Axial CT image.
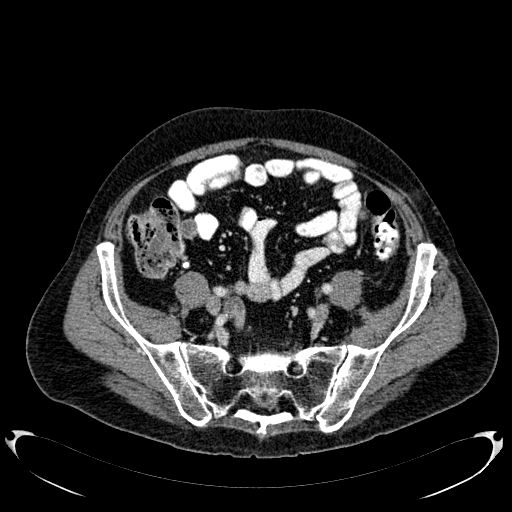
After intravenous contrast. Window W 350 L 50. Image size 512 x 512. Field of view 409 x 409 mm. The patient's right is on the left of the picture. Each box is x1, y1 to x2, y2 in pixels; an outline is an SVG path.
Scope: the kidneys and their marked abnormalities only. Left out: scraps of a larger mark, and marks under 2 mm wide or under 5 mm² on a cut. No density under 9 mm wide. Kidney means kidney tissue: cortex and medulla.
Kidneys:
The slice lies below the level of the kidneys, by about 9 cm; no kidney tissue is cut.